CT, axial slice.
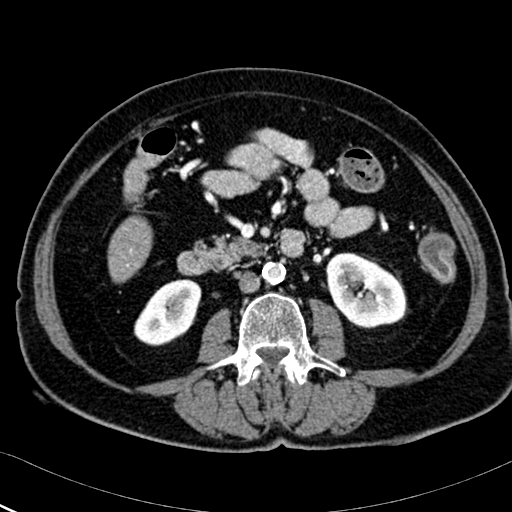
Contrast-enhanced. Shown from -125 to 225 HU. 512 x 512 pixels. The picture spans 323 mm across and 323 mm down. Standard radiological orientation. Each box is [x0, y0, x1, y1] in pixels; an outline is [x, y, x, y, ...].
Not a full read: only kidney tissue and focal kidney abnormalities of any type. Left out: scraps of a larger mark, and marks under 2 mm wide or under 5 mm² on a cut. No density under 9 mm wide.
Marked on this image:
Right kidney tissue: [135, 278, 202, 346]; the slice crosses its lower pole. Left kidney [325, 251, 407, 329].
No focal abnormality is marked in either kidney on this image.